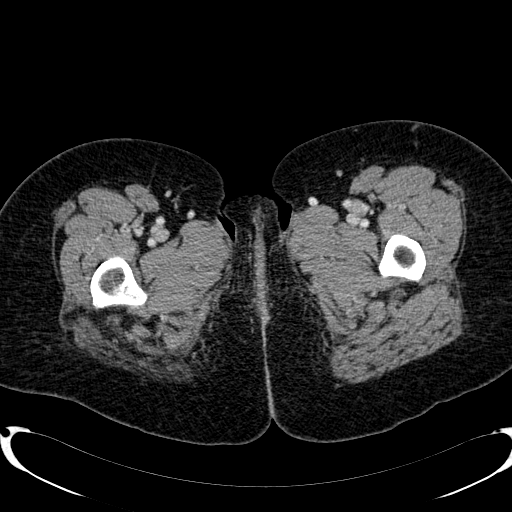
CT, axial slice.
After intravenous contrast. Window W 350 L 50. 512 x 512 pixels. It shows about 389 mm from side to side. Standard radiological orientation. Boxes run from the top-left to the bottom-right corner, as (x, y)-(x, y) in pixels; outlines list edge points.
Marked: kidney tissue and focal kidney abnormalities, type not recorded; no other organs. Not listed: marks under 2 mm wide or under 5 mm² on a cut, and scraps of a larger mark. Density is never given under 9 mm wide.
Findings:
No kidney is on this slice, which lies about 25 cm below the level of the kidneys.